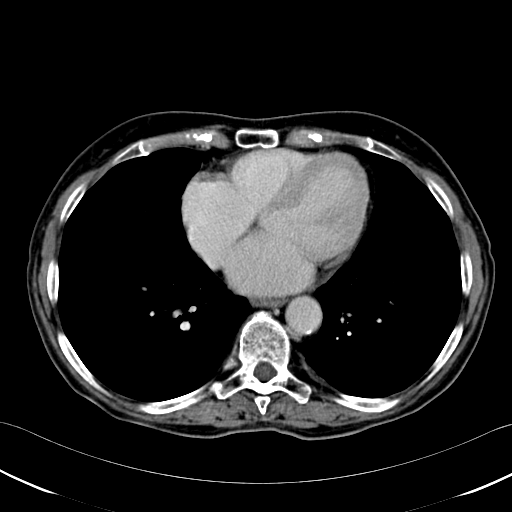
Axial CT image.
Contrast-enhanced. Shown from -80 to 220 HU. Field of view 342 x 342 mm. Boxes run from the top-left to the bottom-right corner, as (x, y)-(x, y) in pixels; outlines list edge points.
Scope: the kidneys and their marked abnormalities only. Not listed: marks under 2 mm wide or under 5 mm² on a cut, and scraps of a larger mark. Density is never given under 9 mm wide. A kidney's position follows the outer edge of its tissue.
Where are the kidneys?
The slice lies above the level of the kidneys, by about 9 cm; no kidney tissue is cut.
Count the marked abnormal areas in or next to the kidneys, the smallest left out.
None.